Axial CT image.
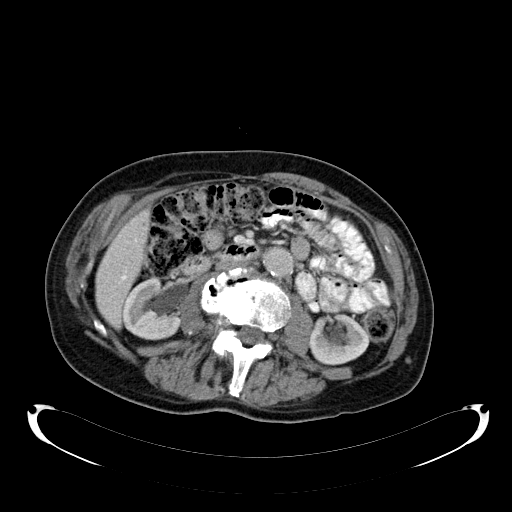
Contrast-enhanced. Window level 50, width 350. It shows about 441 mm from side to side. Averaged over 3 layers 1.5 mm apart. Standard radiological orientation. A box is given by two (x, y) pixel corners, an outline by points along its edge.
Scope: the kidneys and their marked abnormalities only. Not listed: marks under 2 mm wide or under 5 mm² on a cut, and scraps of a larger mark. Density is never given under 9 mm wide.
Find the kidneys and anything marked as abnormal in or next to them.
Right kidney tissue: outline (152, 277) (157, 277) (161, 285) (158, 294) (155, 295) (146, 304) (146, 309) (156, 312) (159, 316) (179, 317) (181, 322) (179, 329) (173, 336) (161, 340) (145, 340) (135, 336) (124, 326) (123, 309) (125, 300) (127, 299) (131, 291) (138, 284) (151, 279), cut through its interpolar region. Left kidney tissue: outline (338, 315) (346, 315) (352, 317) (356, 322) (358, 322) (366, 330) (367, 334) (370, 334) (370, 342) (366, 352) (359, 358) (343, 363) (342, 365) (324, 365) (323, 363) (316, 360) (313, 356) (310, 349) (310, 339) (317, 320) (322, 319) (325, 324) (322, 332) (323, 335) (328, 339) (339, 342) (340, 344) (343, 345) (346, 342) (347, 331) (346, 328) (340, 322) (337, 322) (334, 318).
The left kidney shows no marked abnormality here.